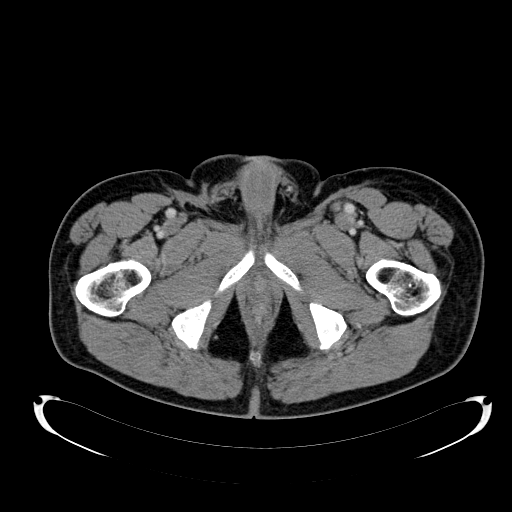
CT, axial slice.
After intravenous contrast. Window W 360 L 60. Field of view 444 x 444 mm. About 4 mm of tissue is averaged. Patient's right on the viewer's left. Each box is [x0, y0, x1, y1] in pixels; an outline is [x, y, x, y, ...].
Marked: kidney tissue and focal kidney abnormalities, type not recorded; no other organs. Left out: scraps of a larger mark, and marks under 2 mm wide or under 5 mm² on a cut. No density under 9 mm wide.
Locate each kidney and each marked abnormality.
No kidney is on this slice, which lies roughly 21 cm below the level of the kidneys.